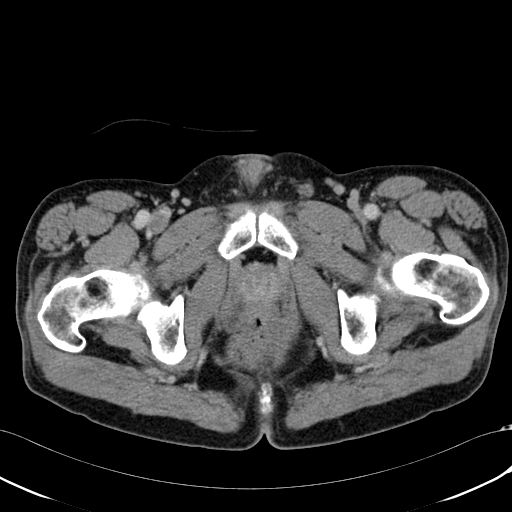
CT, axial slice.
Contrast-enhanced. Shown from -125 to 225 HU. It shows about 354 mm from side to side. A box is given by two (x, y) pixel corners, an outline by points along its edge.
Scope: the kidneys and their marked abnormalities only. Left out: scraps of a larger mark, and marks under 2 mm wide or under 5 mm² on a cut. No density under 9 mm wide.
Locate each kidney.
The slice lies below the level of the kidneys, by roughly 19 cm; no kidney tissue is cut.
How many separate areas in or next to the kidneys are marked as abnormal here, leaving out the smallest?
None.